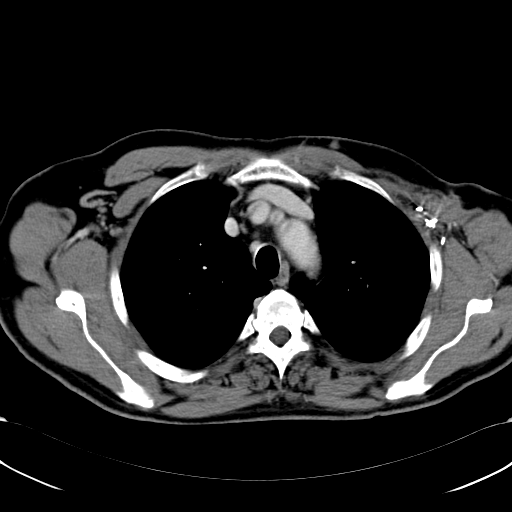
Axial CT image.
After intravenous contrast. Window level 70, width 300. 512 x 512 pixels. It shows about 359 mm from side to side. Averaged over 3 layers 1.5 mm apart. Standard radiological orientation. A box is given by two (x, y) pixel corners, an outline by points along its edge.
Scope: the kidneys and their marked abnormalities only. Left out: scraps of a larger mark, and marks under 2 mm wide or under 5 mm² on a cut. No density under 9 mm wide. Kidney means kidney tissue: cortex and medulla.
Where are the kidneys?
This slice is roughly 23 cm above the level of the kidneys and shows no kidney.
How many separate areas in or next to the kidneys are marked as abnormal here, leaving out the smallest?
None.